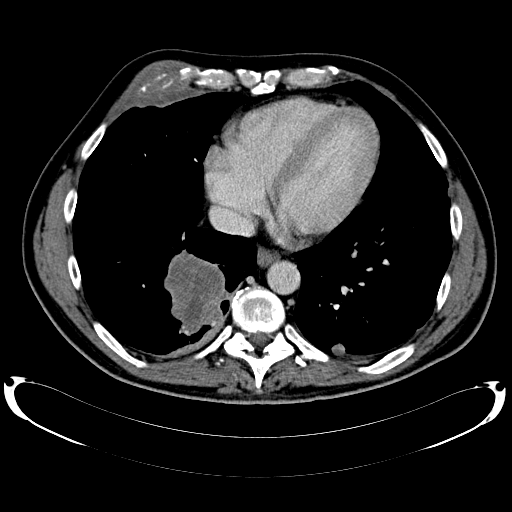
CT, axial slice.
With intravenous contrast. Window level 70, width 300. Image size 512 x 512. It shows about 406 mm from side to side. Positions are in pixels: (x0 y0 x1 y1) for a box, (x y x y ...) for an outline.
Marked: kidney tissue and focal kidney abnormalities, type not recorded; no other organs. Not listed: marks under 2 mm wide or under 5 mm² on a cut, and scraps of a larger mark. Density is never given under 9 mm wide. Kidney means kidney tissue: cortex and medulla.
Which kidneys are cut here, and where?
This slice is roughly 8 cm above the level of the kidneys and shows no kidney.
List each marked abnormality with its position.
None.